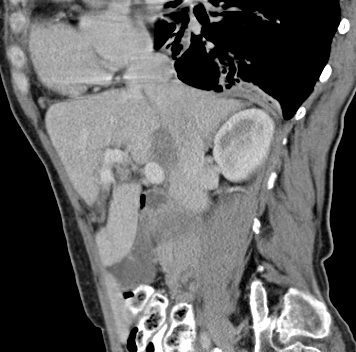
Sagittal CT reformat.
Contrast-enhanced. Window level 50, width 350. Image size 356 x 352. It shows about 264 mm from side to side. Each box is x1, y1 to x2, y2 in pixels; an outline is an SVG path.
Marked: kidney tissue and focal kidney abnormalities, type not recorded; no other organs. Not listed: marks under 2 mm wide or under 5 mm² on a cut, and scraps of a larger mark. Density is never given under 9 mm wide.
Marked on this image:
Right kidney tissue: x1=211 y1=107 x2=276 y2=182.
- Lesion of the right kidney, at x1=210 y1=142 x2=216 y2=147; smaller than 5 mm in this plane.